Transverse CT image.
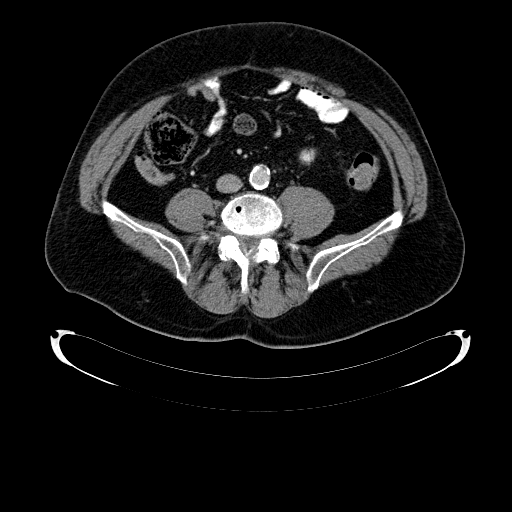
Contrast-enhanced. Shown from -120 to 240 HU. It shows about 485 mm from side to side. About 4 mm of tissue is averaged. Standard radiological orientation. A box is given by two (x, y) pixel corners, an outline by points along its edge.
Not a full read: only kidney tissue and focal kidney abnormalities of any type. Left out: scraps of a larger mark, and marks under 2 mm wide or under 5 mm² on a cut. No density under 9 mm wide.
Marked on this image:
The slice lies below the level of the kidneys, by less than 3 cm; no kidney tissue is cut.